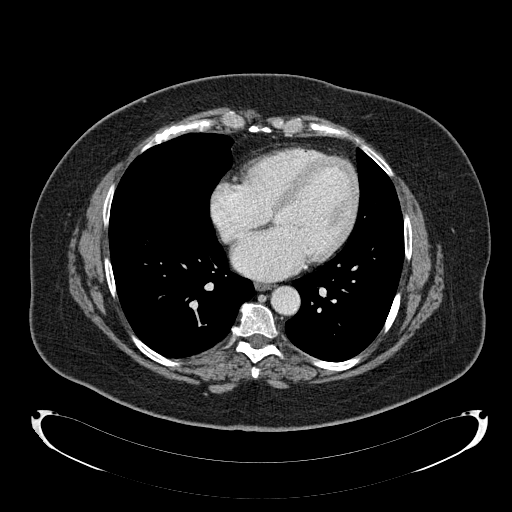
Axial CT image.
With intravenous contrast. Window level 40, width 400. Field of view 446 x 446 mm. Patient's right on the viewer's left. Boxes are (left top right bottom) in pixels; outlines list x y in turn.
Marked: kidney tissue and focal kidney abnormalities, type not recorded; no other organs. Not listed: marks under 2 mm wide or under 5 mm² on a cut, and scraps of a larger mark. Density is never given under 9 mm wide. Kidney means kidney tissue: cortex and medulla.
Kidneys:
The slice lies above the level of the kidneys, by about 11 cm; no kidney tissue is cut.